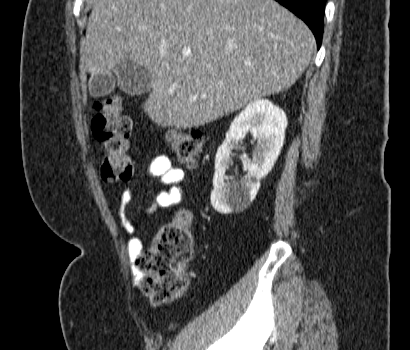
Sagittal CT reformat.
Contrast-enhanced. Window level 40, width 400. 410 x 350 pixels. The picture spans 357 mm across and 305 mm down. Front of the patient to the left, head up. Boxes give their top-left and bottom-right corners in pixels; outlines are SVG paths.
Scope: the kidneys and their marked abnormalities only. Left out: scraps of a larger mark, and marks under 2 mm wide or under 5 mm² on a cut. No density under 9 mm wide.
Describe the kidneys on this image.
Right kidney tissue: outline M255 100H268L276 107H279L281 110L285 112L287 117V126L284 134V144L281 147L279 157L275 160L270 172L260 181V188L258 190V193L250 201V194L252 191L244 183L237 182L242 174H245L247 172L245 168L247 162L251 159L252 155L254 154L257 141L252 137L250 133H249L243 139L242 144L239 148H236L233 151L231 161L225 173L227 178L231 181L230 184H227L225 186V188L230 190L227 194L228 196L225 200L233 213L222 214L215 210L210 200L216 169V155L220 145L225 140L227 131L235 117Z.
| Finding | Site and notes | Size | Density | Location |
|---|---|---|---|---|
| focal lesion, right kidney | lower pole | 28 x 25 mm | average density 15 HU, darker than the nearby kidney tissue (about 125 HU) | outline M230 183H245L252 190L250 196V206L243 212L237 214L230 210L228 204L225 201L228 195L227 193L230 191L225 189L226 187L225 184Z |
| focal lesion, right kidney | posterior lower pole | 7 x 6 mm | - | x1=249 y1=176 x2=258 y2=185 |